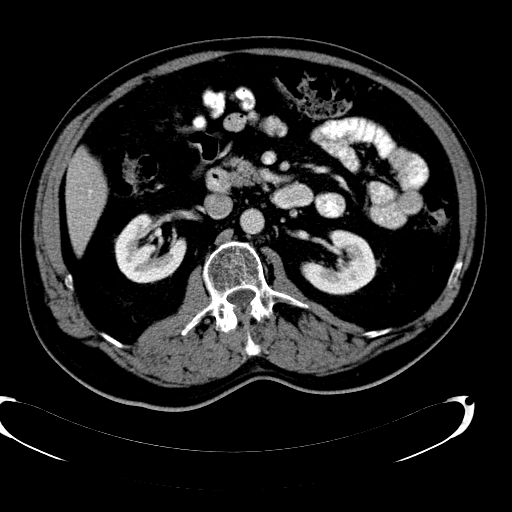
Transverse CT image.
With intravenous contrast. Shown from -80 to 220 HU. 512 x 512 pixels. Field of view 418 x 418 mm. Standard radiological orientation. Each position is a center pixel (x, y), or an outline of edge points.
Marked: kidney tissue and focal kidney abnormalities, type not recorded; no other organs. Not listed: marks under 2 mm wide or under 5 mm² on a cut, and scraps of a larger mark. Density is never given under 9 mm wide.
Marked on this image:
Right kidney tissue: outline (143, 214) (146, 214) (151, 219) (152, 224) (145, 238) (143, 238) (140, 241) (141, 247) (153, 246) (154, 251) (152, 256) (161, 257) (168, 253) (171, 246) (174, 244) (176, 240) (184, 239) (186, 243) (186, 252) (183, 261) (170, 276) (159, 280) (155, 280) (154, 282) (138, 283) (135, 280) (131, 280) (125, 276) (125, 274) (121, 271) (116, 258) (116, 241) (117, 237) (119, 237) (122, 230) (132, 220) (142, 216), at the level of its interpolar region. Left kidney tissue: outline (337, 230) (343, 230) (344, 232) (358, 235) (362, 239) (364, 239) (370, 246) (376, 263) (375, 276) (371, 282) (365, 285) (363, 288) (349, 294) (331, 294) (323, 292) (322, 290) (316, 288) (306, 279) (303, 270) (301, 269) (303, 266) (303, 263) (305, 262) (315, 262) (319, 265) (336, 272) (348, 264) (347, 263) (349, 261) (349, 259) (347, 253) (343, 250) (338, 249) (333, 244) (331, 239) (331, 233) (336, 232); the slice crosses its interpolar region.
No focal abnormality is marked in either kidney on this image.